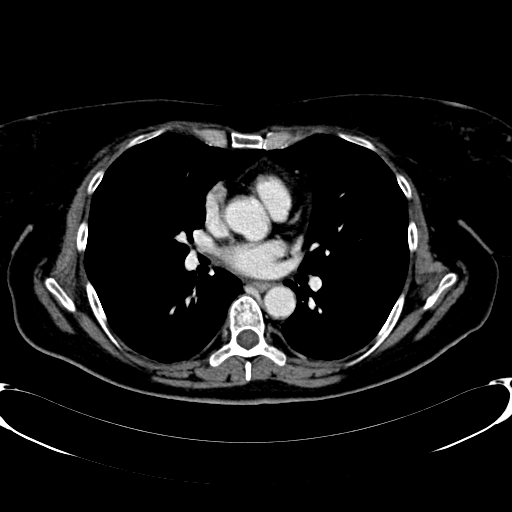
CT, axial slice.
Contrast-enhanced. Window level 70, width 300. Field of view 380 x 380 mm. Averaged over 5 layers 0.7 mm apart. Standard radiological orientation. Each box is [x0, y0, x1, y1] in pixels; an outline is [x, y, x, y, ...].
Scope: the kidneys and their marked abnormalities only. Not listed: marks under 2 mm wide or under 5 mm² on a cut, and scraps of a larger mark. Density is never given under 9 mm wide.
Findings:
The slice lies above the level of the kidney, by roughly 14 cm; no kidney tissue is cut.